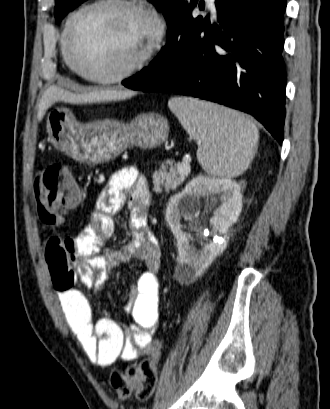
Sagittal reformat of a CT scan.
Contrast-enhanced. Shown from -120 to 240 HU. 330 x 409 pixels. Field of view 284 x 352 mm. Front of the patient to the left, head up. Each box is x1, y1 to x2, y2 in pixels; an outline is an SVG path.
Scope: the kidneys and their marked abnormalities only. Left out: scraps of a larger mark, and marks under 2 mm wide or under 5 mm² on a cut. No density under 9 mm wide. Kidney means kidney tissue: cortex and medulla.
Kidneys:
Left kidney tissue: outline M200 176L205 178H228L240 182L243 181L245 188L242 194V209L229 235L230 244L227 250L219 256L209 267L203 277L201 279H197L196 273L198 269L196 267L191 263H177L176 248L174 244L175 237L172 235L164 216V209L169 201L168 199L183 188L190 179L198 178Z.
[{"finding": "abnormality", "kidney": "left", "site": "anterior lower pole", "size": "23 mm", "density": "about 15 HU inside, close to water in density", "location": "outline M177 263H193L199 269L196 275L199 280L189 286H183L180 284L176 280L174 272Z"},
{"finding": "abnormality", "kidney": "left", "site": "anterior part", "size": "25 mm", "density": "average density 10 HU, darker than the nearby kidney tissue (about 85 HU)", "location": "outline M183 193H200L201 194V200L200 201L201 209L189 216H182L179 214L177 209V204Z"}]